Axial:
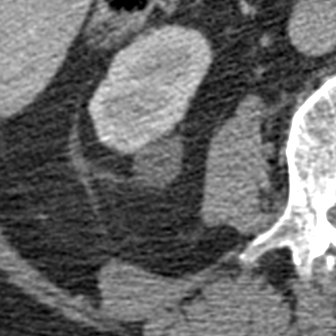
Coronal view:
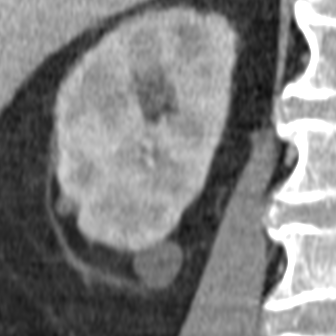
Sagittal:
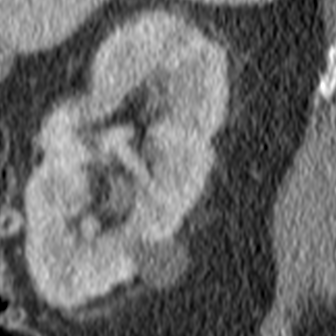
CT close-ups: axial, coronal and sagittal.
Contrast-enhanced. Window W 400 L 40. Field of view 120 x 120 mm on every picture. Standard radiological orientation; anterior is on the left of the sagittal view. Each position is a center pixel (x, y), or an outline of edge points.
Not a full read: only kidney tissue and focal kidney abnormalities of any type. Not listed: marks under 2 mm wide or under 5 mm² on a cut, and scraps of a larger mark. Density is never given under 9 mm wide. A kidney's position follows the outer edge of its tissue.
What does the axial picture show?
Right kidney tissue: outline (161, 26) (181, 26) (183, 28) (189, 28) (199, 32) (208, 43) (208, 49) (210, 51) (208, 67) (185, 113) (173, 127) (173, 133) (175, 134) (173, 137) (159, 136) (151, 140) (137, 156) (130, 152) (115, 152) (104, 146) (94, 133) (92, 117) (90, 115) (90, 103) (104, 80) (111, 61) (119, 51) (144, 34) (152, 30) (157, 30); the slice crosses its lower third.
[{"finding": "focal abnormality", "kidney": "right", "site": "posterior part", "size": "20 x 15 mm", "density": "attenuation near 20 HU, close to water in density", "location": "center (157, 162)"}]
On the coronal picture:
Right kidney tissue: outline (169, 7) (195, 7) (201, 11) (217, 12) (225, 16) (232, 25) (235, 31) (235, 41) (230, 65) (229, 114) (222, 138) (212, 156) (206, 182) (200, 193) (181, 214) (180, 219) (169, 239) (167, 241) (159, 242) (145, 250) (141, 250) (135, 257) (131, 257) (124, 251) (114, 249) (98, 241) (89, 240) (80, 229) (78, 212) (65, 195) (59, 183) (58, 163) (60, 159) (60, 152) (57, 146) (53, 118) (59, 98) (59, 89) (65, 76) (115, 24) (120, 23) (130, 16) (140, 15) (147, 11) (163, 11).
[{"finding": "focal abnormality", "kidney": "right", "site": "medial lower third", "size": "18 x 15 mm", "location": "center (156, 265)"}]
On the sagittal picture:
Right kidney tissue: outline (146, 11) (184, 12) (207, 36) (219, 43) (228, 75) (227, 116) (225, 124) (213, 142) (213, 161) (203, 193) (187, 215) (173, 240) (152, 246) (144, 250) (137, 257) (135, 261) (141, 273) (140, 274) (135, 274) (129, 279) (118, 283) (106, 293) (94, 297) (77, 308) (58, 307) (49, 304) (36, 290) (29, 274) (26, 259) (26, 189) (33, 168) (45, 155) (37, 138) (43, 131) (45, 122) (54, 109) (64, 103) (74, 103) (81, 106) (87, 96) (96, 98) (98, 101) (97, 105) (100, 108) (98, 123) (93, 125) (90, 128) (90, 131) (85, 134) (81, 128) (79, 130) (85, 136) (85, 147) (90, 156) (83, 167) (86, 174) (84, 203) (81, 215) (68, 223) (68, 228) (80, 241) (94, 241) (113, 231) (130, 216) (138, 197) (140, 181) (150, 168) (148, 154) (155, 121) (171, 109) (170, 77) (166, 74) (152, 74) (141, 80) (128, 95) (92, 97) (92, 70) (101, 42) (107, 35) (119, 25) (132, 20) (140, 13).
[{"finding": "focal abnormality", "kidney": "right", "site": "posterior lower third", "size": "20 x 17 mm", "location": "center (161, 264)"}]
Axial center (157, 162), coronal center (156, 265) and sagittal center (161, 264) show the same focal abnormality: right kidney, posterior lower third, 17 x 20 x 17 mm (transverse x AP x craniocaudal).